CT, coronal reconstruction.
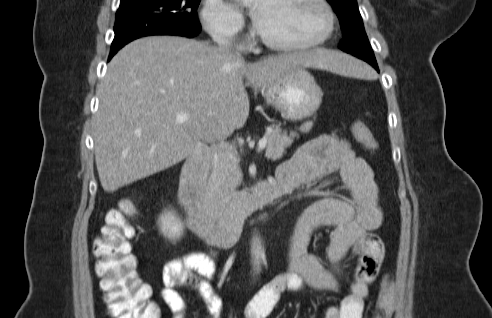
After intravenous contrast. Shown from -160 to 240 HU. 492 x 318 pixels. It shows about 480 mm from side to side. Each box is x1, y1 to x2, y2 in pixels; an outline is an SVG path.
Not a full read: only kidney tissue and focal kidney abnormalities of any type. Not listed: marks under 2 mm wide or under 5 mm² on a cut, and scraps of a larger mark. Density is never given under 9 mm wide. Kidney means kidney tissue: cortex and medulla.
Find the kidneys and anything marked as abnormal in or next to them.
Right kidney tissue: outline M166 214L175 215L182 222V232L176 237L172 238L169 237L162 230L160 217L162 215Z. The left kidney is not seen on this cut.
No abnormality is recorded in the right kidney on this cut.